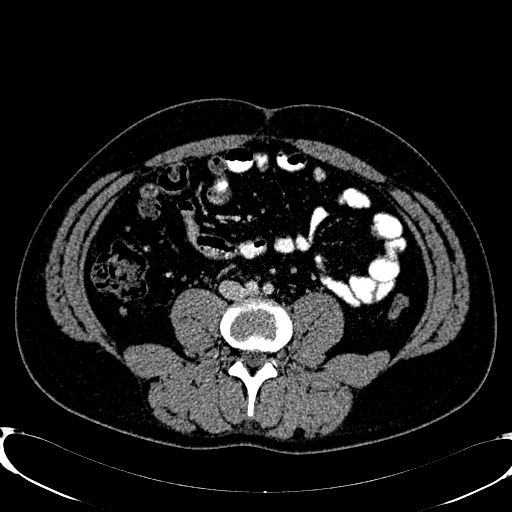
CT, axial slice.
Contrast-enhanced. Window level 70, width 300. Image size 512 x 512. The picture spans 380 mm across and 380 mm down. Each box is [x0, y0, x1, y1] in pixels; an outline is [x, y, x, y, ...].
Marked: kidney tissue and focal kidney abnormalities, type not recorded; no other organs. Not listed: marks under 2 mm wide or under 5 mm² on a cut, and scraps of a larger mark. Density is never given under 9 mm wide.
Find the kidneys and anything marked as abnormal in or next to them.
The slice lies below the level of the kidneys, by about 5 cm; no kidney tissue is cut.